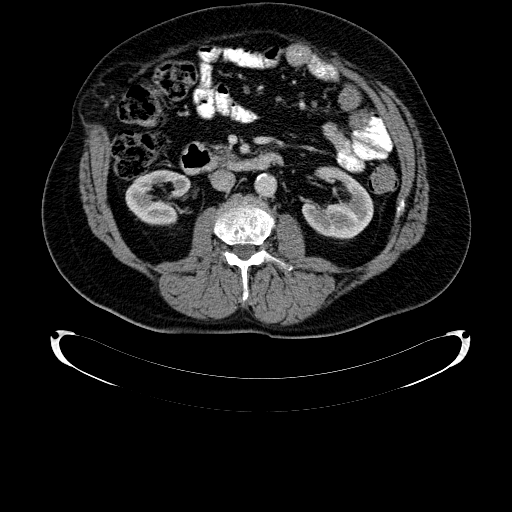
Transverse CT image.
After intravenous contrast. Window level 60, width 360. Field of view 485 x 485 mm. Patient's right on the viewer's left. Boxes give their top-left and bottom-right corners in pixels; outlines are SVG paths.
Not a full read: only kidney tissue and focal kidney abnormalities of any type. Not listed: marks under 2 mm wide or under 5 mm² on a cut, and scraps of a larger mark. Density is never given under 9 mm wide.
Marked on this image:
Right kidney tissue: outline M159 170H168L184 175L189 179L191 185L188 191L183 195L179 196L172 195V191L175 188L173 185L169 182L158 183L154 185L148 192L152 195L153 202H164L166 204H172L171 205L174 208L177 215L176 222L172 225H150L144 222L139 219L130 209L126 200V192L139 176H143Z. Left kidney tissue: outline M321 168L336 169L353 177L372 198L374 206L372 220L359 234L352 239H339L334 238L333 236L321 234L312 228L305 220L302 212L303 205L305 203L315 205L318 209L324 210L329 206L347 204L350 200V197L352 196V195L348 192L345 186L337 179L333 177H317V170Z, at the level of its interpolar region.
The right kidney shows no marked focal abnormality here.